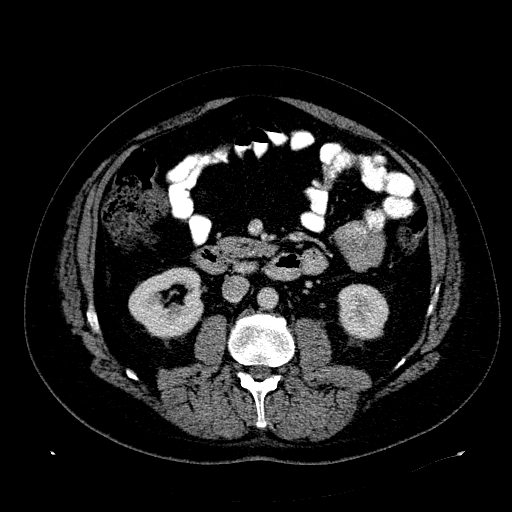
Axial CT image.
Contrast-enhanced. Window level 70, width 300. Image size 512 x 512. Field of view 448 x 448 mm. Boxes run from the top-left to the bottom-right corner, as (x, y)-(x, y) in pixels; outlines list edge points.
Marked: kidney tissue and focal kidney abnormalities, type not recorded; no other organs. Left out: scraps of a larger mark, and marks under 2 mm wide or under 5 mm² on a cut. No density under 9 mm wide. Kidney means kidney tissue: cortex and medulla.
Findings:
Right kidney (127, 267)-(205, 339). Left kidney (337, 282)-(391, 341), cut through its lower pole.
No focal abnormality is marked in either kidney on this image.